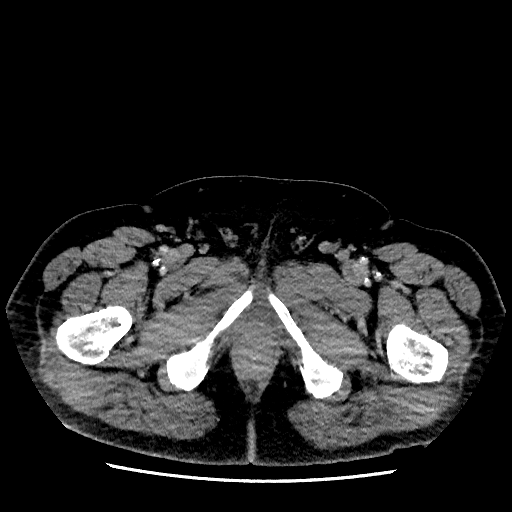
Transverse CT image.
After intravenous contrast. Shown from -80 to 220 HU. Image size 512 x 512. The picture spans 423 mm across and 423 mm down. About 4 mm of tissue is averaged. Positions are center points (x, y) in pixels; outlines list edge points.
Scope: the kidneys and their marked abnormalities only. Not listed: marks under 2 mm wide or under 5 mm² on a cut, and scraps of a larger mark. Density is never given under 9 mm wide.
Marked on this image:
The slice lies below the level of the kidneys, by roughly 19 cm; no kidney tissue is cut.